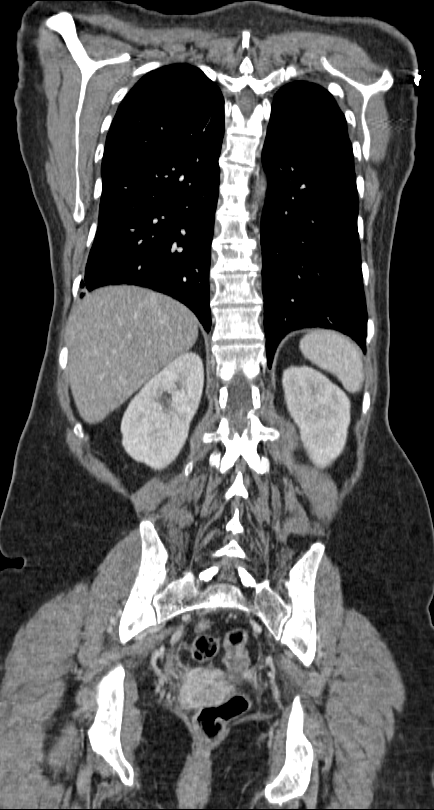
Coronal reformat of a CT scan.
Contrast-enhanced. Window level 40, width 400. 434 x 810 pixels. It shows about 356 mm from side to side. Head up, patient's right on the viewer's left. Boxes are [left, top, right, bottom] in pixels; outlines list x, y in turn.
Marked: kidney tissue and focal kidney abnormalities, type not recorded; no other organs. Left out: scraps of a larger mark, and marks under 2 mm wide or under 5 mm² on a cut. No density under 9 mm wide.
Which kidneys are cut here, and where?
Right kidney tissue: [119, 351, 205, 470]. The left renal parenchyma is at [281, 366, 353, 472].
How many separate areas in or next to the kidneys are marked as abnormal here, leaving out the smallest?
None.
No abnormality is recorded in either kidney on this cut.